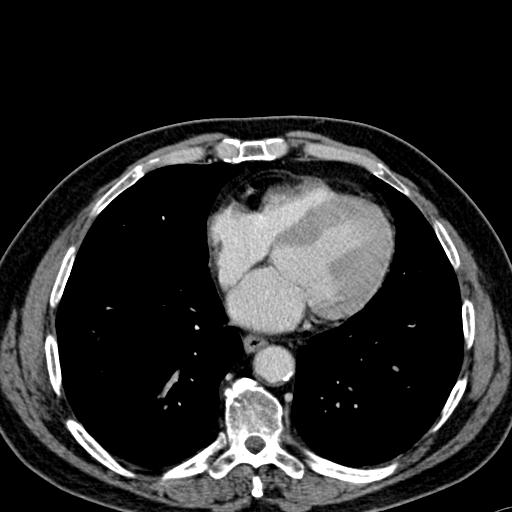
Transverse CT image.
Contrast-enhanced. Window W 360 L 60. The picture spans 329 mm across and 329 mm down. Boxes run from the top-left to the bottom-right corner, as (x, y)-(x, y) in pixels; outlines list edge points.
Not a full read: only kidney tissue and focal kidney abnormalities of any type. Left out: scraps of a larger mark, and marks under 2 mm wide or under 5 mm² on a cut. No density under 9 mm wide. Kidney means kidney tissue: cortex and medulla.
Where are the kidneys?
This slice is about 7 cm above the level of the kidneys and shows no kidney.
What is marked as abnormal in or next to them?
None.